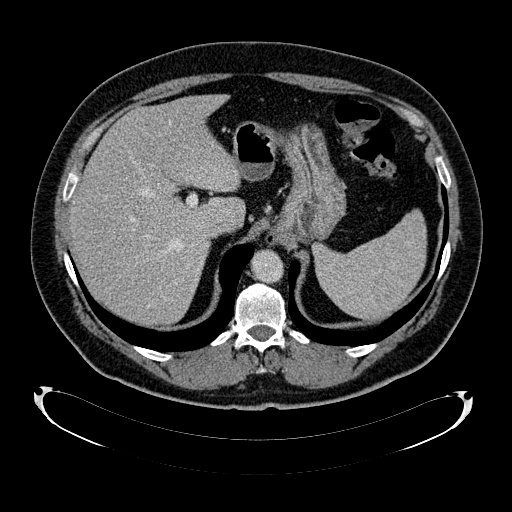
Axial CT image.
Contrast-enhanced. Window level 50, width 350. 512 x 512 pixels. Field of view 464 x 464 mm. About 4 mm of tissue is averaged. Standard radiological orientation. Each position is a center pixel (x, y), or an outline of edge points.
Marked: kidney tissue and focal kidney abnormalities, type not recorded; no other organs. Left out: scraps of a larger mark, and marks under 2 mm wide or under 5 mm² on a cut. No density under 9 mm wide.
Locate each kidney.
No kidney is on this slice, which lies roughly 3 cm above the level of the kidneys.
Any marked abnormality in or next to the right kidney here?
No.
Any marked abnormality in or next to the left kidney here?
No.